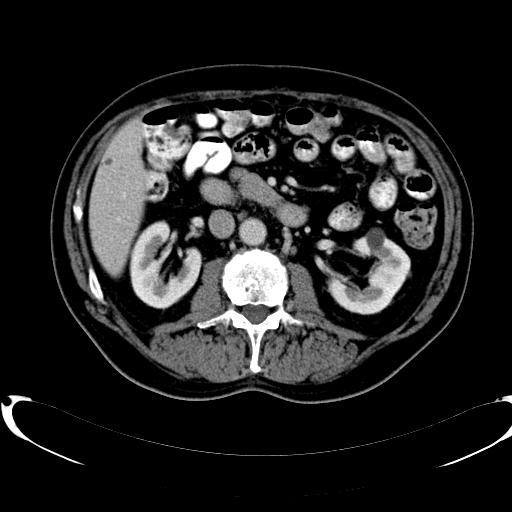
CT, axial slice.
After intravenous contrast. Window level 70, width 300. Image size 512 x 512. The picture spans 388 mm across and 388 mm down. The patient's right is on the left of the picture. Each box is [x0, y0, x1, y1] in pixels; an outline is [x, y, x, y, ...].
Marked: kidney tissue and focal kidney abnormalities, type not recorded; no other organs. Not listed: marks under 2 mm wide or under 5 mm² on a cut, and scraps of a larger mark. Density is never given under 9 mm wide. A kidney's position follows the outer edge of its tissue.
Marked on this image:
Right kidney tissue: [129, 220, 204, 310], cut through its interpolar region. Left kidney tissue: outline [366, 236, 367, 243, 372, 250, 377, 250, 382, 244, 385, 237, 397, 245, 399, 245, 411, 260, 410, 271, 406, 273, 407, 278, 401, 289, 389, 303, 389, 305, 377, 313, 358, 313, 341, 306, 336, 302, 329, 288, 329, 280, 331, 279, 335, 279, 344, 285, 348, 285, 354, 288, 362, 288, 366, 286, 369, 278, 376, 269, 378, 264, 374, 256, 361, 256, 354, 248, 355, 241], at the level of its interpolar region.
The left kidney has a focal abnormality of 18 mm, anterior part, at [366, 227, 385, 252]; mean about 15 HU, near water density. Left renal focal abnormality, at [405, 270, 412, 278]; seen only at its margin on this cut.
No focal abnormality is recorded in the right kidney on this cut.